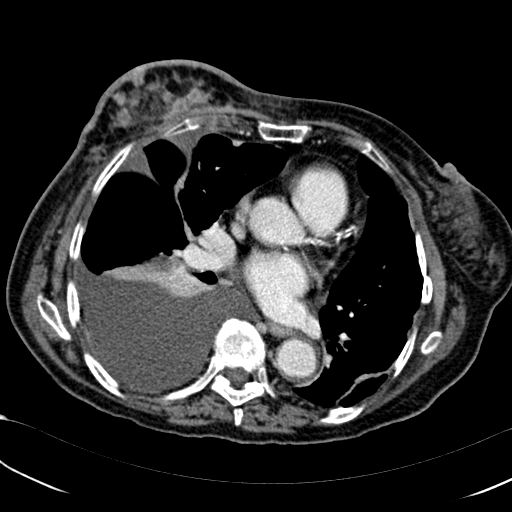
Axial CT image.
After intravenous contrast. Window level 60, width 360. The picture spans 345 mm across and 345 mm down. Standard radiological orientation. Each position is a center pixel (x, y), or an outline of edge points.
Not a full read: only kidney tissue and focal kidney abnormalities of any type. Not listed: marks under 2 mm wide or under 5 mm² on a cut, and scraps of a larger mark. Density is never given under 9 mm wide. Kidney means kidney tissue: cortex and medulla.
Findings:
The slice lies above the level of the kidney, by about 10 cm; no kidney tissue is cut.